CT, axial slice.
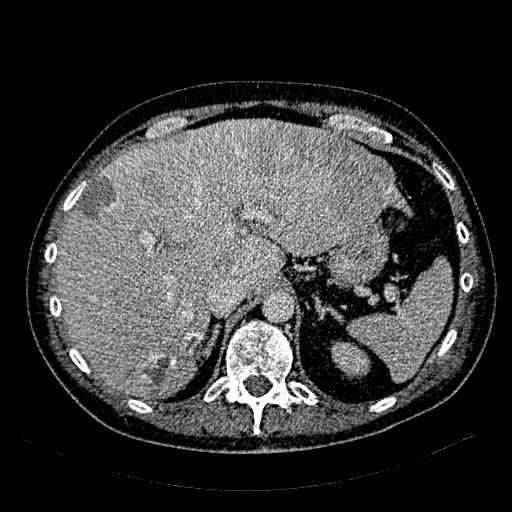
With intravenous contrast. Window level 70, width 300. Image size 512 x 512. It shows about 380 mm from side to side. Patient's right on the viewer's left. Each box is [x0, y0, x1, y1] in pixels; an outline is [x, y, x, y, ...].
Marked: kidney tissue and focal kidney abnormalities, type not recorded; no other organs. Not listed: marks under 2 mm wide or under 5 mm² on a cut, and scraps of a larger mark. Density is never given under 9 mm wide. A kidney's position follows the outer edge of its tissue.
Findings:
The right kidney is not seen on this cut. The left renal parenchyma is at [329, 339, 372, 378], cut through its upper pole.
No abnormality is recorded in the left kidney on this cut.